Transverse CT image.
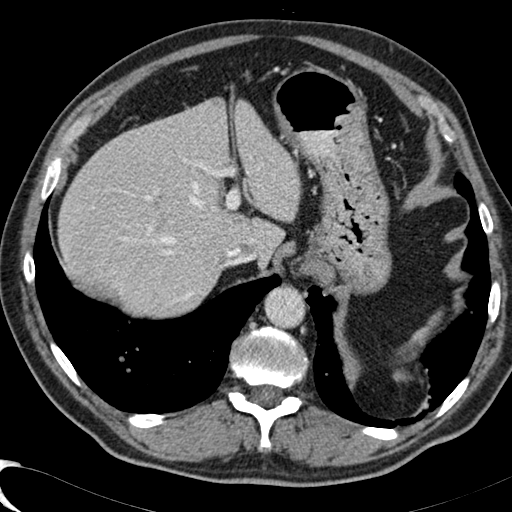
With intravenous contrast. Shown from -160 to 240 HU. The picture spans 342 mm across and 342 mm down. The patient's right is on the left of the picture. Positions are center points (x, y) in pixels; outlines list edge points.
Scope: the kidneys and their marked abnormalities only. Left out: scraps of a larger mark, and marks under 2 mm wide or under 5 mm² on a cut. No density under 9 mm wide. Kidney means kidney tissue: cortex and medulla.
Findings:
The slice lies above the level of the kidneys, by about 3 cm; no kidney tissue is cut.